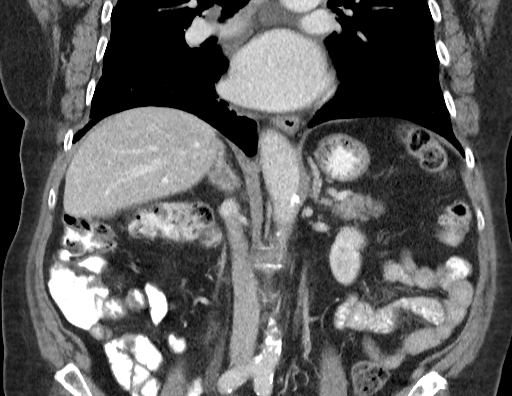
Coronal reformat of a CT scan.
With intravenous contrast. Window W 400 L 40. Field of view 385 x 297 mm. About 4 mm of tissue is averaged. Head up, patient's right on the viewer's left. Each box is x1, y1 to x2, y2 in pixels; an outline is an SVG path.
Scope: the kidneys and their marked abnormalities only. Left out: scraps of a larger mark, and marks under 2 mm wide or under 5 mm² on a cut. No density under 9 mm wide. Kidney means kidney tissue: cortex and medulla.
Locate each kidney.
The right kidney is not seen on this cut. Left kidney tissue: outline M350 228L360 232L365 238V241L360 251L361 263L359 266L356 279L351 283H345L335 278L331 269L330 255L332 251V246L339 233L344 229Z.
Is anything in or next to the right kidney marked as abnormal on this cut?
No.
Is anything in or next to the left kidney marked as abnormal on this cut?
No. The left kidney shows no marked focal lesion here.